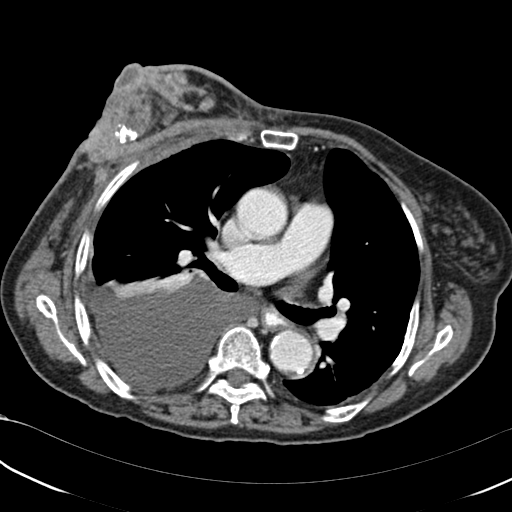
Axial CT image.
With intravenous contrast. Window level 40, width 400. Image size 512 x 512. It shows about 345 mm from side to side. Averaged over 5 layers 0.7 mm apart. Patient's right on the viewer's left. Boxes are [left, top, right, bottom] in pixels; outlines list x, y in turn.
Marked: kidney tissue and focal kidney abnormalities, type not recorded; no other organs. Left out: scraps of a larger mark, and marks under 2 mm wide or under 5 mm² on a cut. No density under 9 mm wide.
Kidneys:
The slice lies above the level of the kidney, by about 13 cm; no kidney tissue is cut.